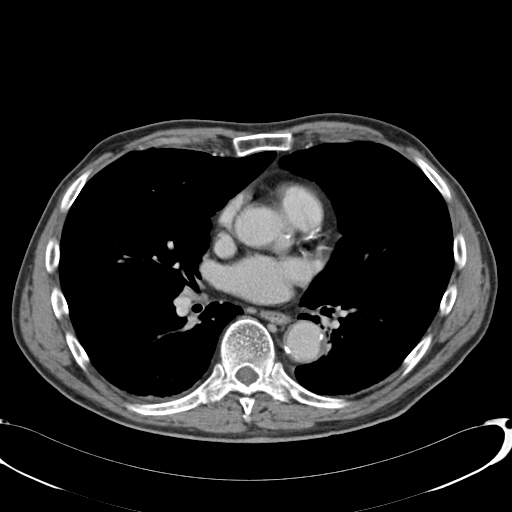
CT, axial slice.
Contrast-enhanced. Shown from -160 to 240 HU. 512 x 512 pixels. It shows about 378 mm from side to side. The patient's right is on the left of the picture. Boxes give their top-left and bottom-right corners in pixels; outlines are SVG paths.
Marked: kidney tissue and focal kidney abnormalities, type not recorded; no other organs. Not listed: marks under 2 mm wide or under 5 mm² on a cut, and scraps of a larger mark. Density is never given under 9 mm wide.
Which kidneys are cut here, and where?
The slice lies above the level of the kidneys, by about 14 cm; no kidney tissue is cut.
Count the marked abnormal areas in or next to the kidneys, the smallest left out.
None.